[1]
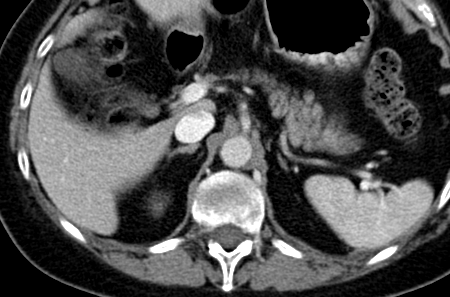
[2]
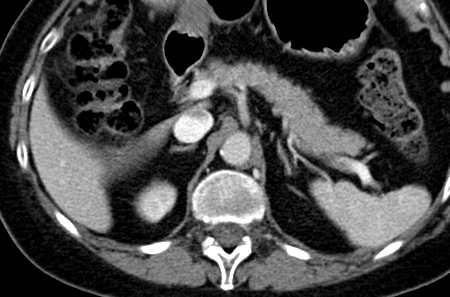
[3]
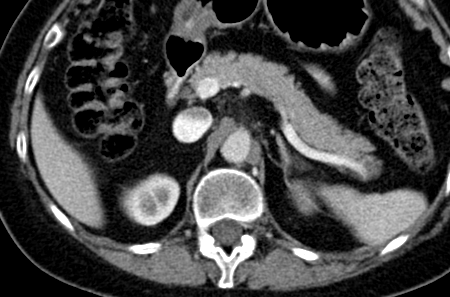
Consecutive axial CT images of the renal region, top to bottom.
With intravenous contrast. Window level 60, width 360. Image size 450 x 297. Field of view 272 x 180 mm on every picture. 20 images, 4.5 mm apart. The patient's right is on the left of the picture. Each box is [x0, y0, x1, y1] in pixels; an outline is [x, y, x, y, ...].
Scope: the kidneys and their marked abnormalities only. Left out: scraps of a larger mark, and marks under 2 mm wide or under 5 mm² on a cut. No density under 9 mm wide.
The right kidney comes into view on image 2. Left kidney: first seen on image 3. Images 1 to 3: no focal abnormality recorded.
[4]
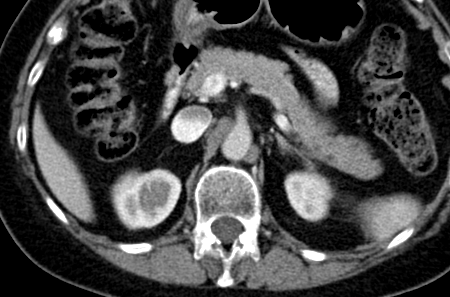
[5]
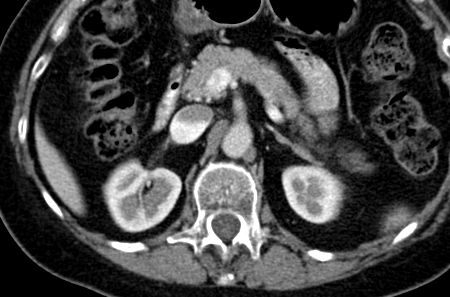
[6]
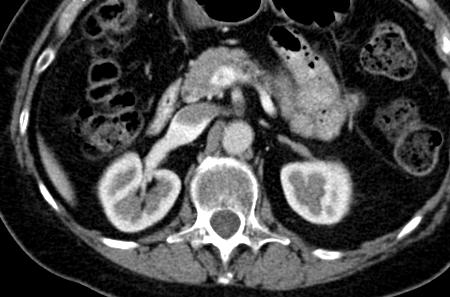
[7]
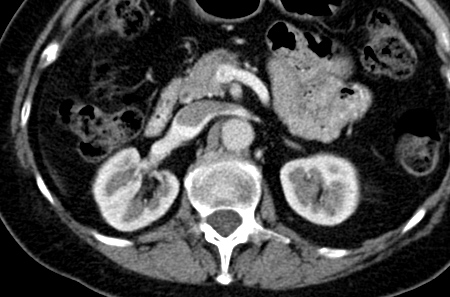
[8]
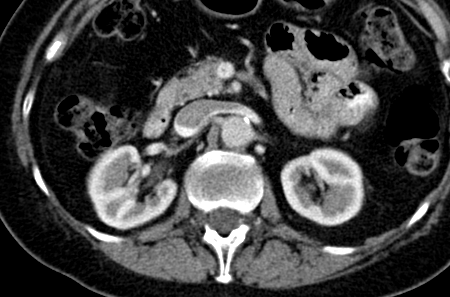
On image 7, right kidney [92, 147, 182, 233] and left kidney [278, 152, 360, 228]. No focal abnormality is marked on images 4 to 8.
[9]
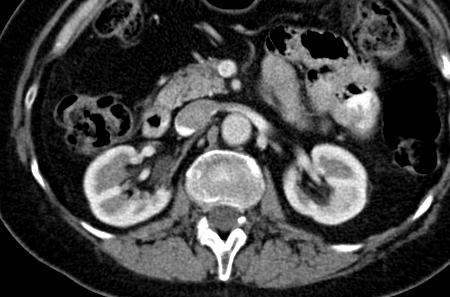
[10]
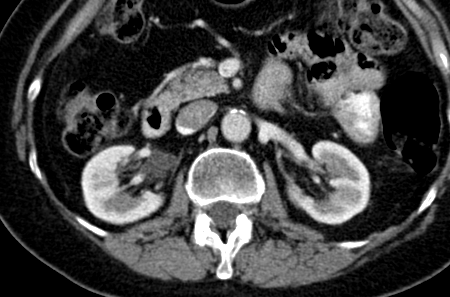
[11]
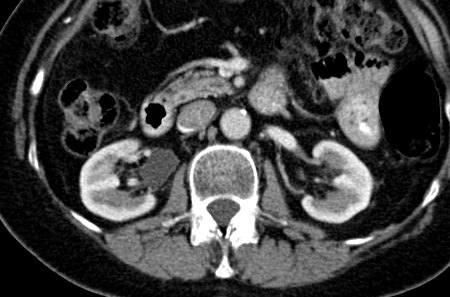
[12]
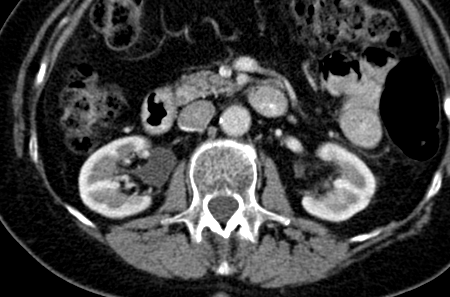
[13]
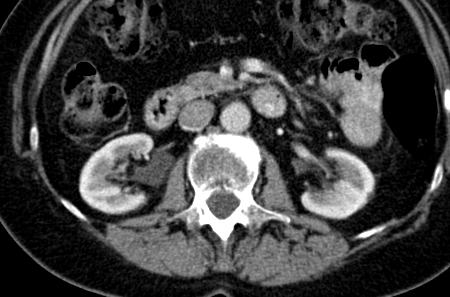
On image 10, right kidney [80, 143, 165, 226] and left kidney [286, 138, 372, 226]. The left kidney has a focal abnormality of 6 x 5 mm, lateral part, at the junction of the lower pole and mid portion, on image 13 at [365, 191, 375, 202].
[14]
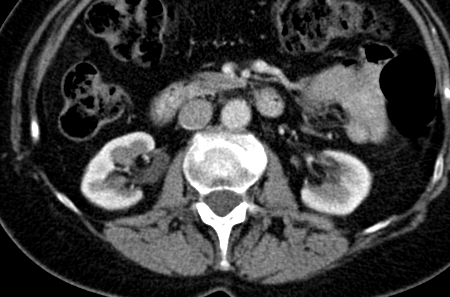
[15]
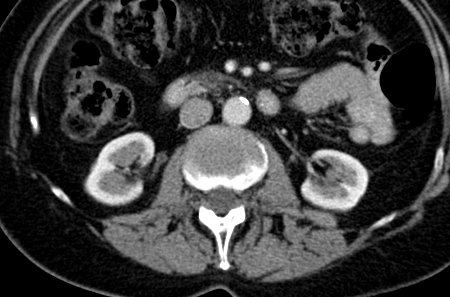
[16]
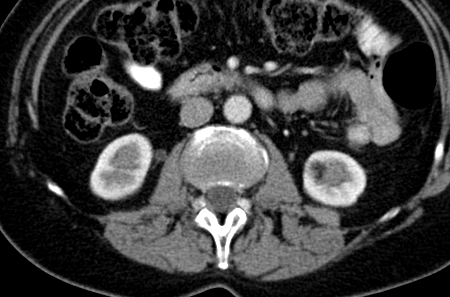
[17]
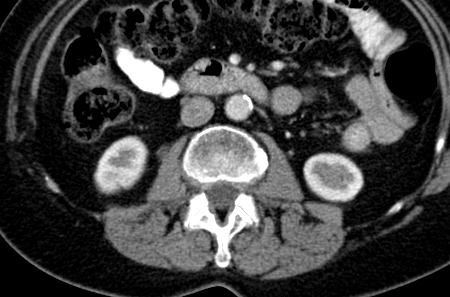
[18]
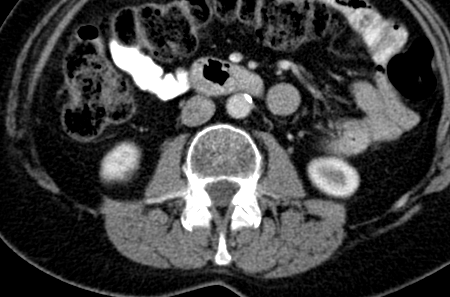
On image 15, right kidney [83, 130, 157, 206] and left kidney [300, 147, 370, 211]. The right kidney ends on image 18.
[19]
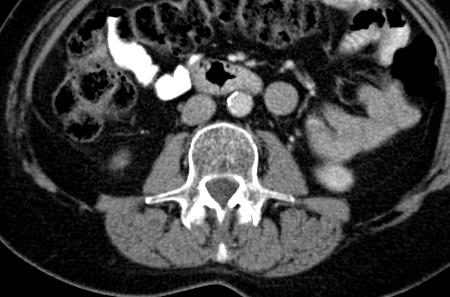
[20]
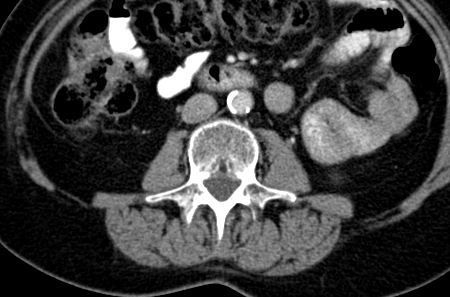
Images 19 to 20: no focal abnormality recorded. The left kidney ends on image 19.
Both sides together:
Right kidney: about 9 cm long, about 80 mL of kidney tissue, no marked focal abnormalities.
The left kidney measures about 8.5 cm from pole to pole (tissue volume about 70 mL), with one marked focal abnormality.